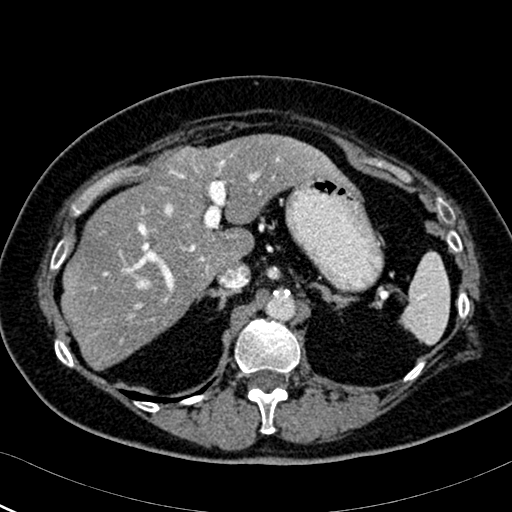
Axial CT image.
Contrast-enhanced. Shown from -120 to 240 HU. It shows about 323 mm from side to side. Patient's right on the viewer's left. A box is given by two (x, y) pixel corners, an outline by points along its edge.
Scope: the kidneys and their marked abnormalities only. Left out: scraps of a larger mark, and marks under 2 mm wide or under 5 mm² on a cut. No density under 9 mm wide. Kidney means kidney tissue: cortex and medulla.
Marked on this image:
The slice lies above the level of the kidneys, by less than 3 cm; no kidney tissue is cut.